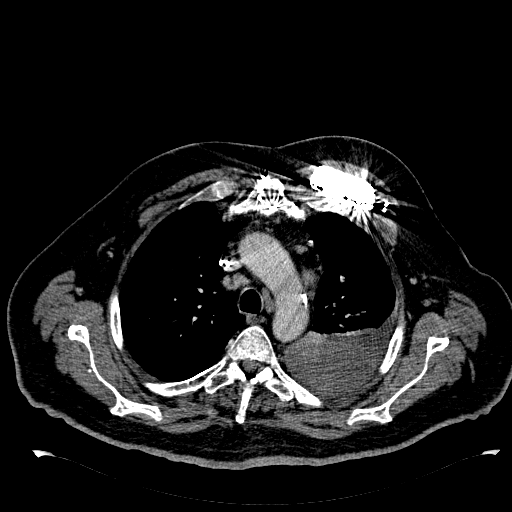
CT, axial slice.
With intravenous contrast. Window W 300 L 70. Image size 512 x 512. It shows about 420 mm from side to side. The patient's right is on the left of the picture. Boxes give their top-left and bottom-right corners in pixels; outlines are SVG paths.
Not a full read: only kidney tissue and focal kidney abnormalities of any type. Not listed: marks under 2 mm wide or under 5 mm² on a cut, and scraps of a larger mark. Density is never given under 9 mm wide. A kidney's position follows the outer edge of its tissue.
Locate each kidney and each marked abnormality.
This slice is roughly 21 cm above the level of the kidneys and shows no kidney.